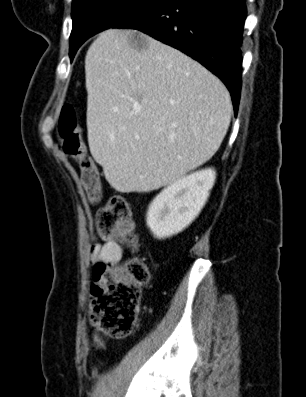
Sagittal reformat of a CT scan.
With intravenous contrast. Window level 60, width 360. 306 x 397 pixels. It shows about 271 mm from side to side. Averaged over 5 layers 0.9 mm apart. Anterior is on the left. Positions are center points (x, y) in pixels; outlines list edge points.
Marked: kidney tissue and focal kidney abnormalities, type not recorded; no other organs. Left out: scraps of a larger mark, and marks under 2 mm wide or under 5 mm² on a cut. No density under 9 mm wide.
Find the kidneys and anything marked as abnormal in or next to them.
Right kidney tissue: outline (204, 168) (213, 168) (215, 170) (215, 183) (209, 193) (205, 205) (195, 220) (178, 233) (166, 238) (156, 238) (149, 230) (146, 223) (147, 210) (154, 197) (169, 183) (182, 176).
No focal abnormality is marked in the right kidney on this image.